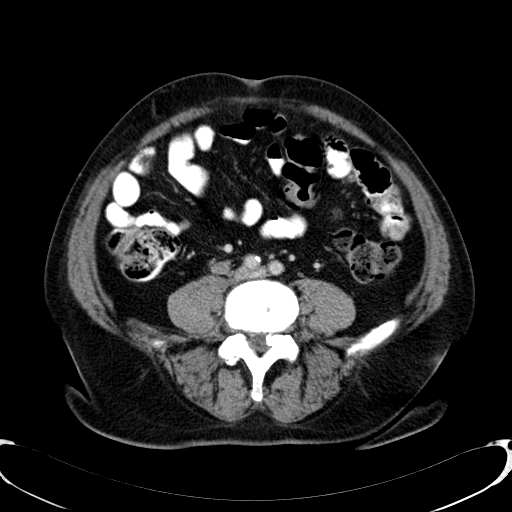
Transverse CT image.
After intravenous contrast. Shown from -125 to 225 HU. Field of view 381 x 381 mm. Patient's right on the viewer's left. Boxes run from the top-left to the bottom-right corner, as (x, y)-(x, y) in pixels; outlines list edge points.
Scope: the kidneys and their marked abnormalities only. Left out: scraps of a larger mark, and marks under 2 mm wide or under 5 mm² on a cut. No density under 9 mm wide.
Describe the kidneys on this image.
The slice lies below the level of the kidneys, by roughly 3 cm; no kidney tissue is cut.